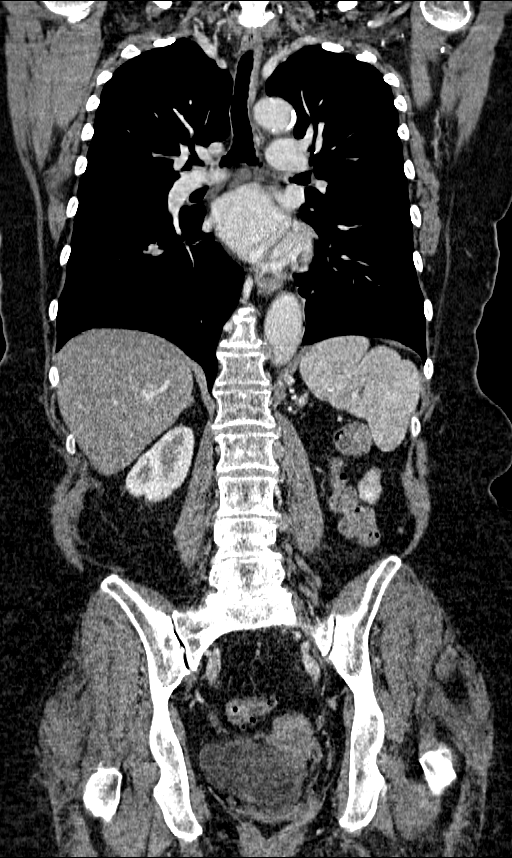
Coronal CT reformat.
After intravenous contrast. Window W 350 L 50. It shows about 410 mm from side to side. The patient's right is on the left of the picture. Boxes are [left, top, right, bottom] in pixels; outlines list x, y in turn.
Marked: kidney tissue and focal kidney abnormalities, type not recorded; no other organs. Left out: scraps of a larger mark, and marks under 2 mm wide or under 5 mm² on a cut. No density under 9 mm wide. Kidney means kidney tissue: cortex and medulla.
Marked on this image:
Right kidney [124, 423, 193, 500]. No left kidney on this image.
No lesion is recorded in the right kidney on this cut.